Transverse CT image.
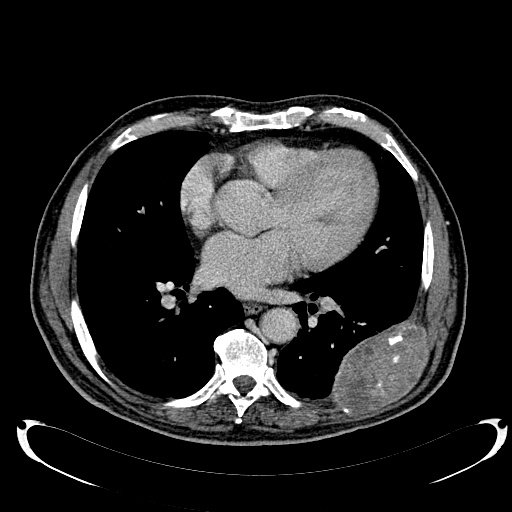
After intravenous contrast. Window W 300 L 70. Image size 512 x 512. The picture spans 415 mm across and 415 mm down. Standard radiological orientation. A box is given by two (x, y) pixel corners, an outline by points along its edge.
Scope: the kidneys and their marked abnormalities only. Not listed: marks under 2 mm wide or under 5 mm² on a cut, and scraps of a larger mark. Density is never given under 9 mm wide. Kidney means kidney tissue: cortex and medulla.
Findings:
No kidney is on this slice, which lies roughly 14 cm above the level of the kidneys.